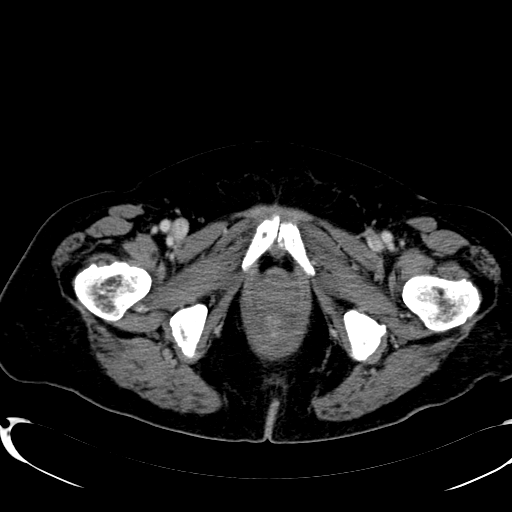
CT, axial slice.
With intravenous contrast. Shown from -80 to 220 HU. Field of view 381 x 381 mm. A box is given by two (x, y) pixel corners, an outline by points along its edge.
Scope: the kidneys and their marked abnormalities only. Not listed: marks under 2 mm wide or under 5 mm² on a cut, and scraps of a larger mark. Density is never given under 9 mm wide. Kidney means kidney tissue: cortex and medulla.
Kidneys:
The slice lies below the level of the kidneys, by about 19 cm; no kidney tissue is cut.